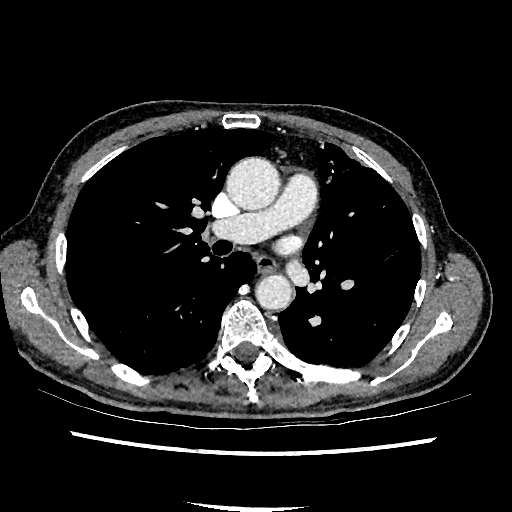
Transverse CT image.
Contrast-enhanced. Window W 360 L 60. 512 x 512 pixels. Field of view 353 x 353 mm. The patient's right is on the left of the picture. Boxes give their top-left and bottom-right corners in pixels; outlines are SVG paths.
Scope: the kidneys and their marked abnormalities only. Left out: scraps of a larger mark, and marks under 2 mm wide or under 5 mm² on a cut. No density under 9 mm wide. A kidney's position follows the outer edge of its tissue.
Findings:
This slice is roughly 13 cm above the level of the kidneys and shows no kidney.